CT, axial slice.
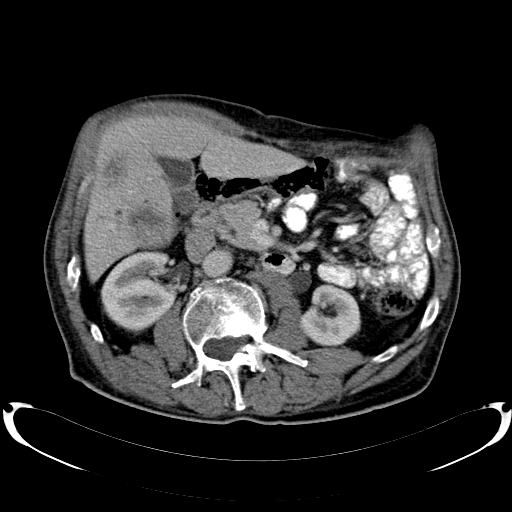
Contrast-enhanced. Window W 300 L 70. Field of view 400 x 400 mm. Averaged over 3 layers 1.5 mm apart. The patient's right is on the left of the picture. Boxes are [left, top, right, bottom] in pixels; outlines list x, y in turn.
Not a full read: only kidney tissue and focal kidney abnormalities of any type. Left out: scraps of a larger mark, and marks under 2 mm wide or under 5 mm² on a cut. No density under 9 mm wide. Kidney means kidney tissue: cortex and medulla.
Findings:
Right kidney [99, 250, 181, 332]. Left kidney tissue: [299, 282, 363, 348]; the slice crosses its lower third.
No focal abnormality is marked in either kidney on this image.